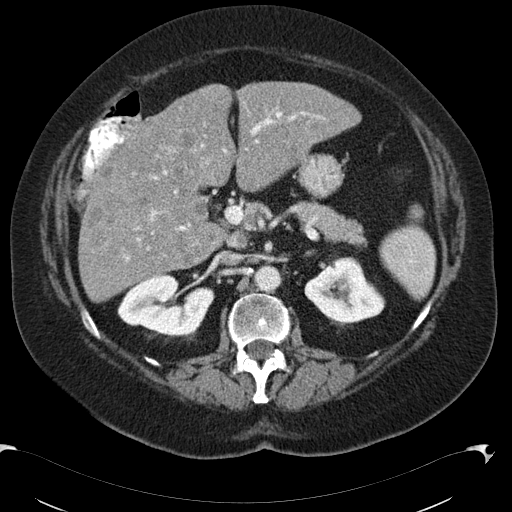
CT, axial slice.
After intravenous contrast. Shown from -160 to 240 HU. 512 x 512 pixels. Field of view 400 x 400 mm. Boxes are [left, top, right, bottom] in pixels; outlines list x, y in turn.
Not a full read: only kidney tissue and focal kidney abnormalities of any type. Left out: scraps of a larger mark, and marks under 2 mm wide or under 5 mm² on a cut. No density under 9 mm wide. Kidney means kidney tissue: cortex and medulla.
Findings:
The right renal parenchyma is at [116, 274, 216, 337], cut through its middle third. Left kidney [303, 257, 386, 325].
Focal lesion of the left kidney, at [329, 262, 336, 269]; smaller than 5 mm in this plane.
The right kidney shows no marked focal lesion here.